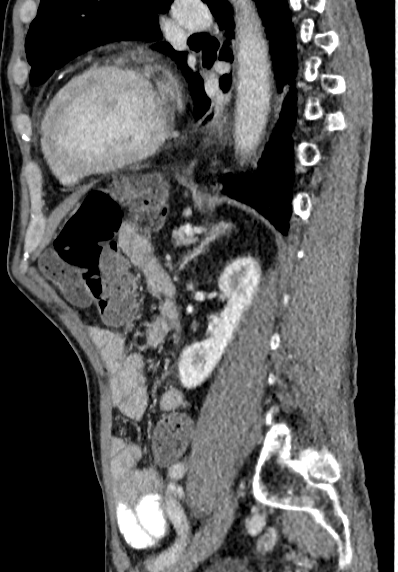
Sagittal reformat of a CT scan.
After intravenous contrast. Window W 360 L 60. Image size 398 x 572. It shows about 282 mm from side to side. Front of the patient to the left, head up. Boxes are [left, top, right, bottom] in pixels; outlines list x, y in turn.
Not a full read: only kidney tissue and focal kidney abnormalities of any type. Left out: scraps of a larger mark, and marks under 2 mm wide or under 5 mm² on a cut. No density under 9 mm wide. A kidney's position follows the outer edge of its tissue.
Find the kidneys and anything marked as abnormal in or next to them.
Left kidney tissue: outline [245, 256, 252, 257, 258, 263, 261, 274, 258, 288, 247, 306, 243, 316, 237, 325, 237, 328, 230, 343, 215, 369, 199, 385, 194, 387, 185, 387, 182, 385, 179, 379, 179, 360, 181, 354, 186, 347, 193, 343, 209, 338, 213, 335, 213, 330, 216, 327, 216, 323, 220, 318, 226, 303, 222, 289, 218, 282, 220, 275, 229, 263, 239, 257].
No focal abnormality is marked in the left kidney on this image.